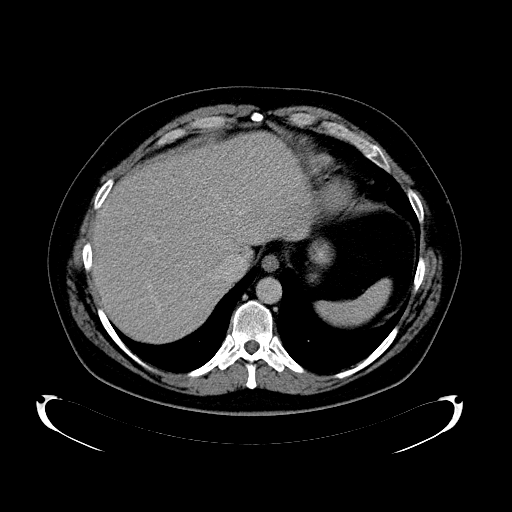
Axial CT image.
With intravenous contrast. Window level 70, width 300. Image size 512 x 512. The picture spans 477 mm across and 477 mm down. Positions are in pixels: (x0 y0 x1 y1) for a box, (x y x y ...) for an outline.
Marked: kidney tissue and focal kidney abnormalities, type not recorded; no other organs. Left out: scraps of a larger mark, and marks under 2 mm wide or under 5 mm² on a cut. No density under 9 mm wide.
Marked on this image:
This slice is roughly 6 cm above the level of the kidneys and shows no kidney.